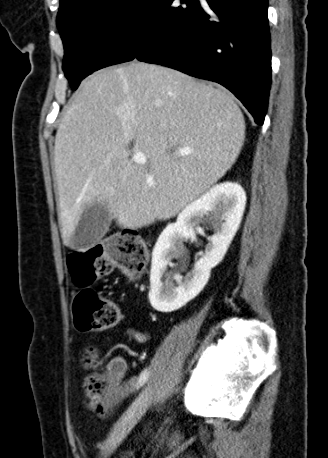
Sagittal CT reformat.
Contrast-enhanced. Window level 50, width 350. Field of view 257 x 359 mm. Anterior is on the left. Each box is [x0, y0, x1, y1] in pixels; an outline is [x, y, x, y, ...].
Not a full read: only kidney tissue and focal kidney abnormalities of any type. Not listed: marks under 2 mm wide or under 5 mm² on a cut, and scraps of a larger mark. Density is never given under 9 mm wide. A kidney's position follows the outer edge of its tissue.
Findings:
Right kidney tissue: outline [226, 182, 239, 185, 243, 189, 246, 193, 246, 204, 240, 226, 227, 250, 225, 257, 211, 271, 211, 274, 198, 294, 189, 302, 169, 313, 158, 311, 151, 305, 149, 299, 151, 262, 156, 242, 162, 232, 168, 226, 176, 221, 186, 206, 218, 185].
The right kidney shows no marked focal lesion here.